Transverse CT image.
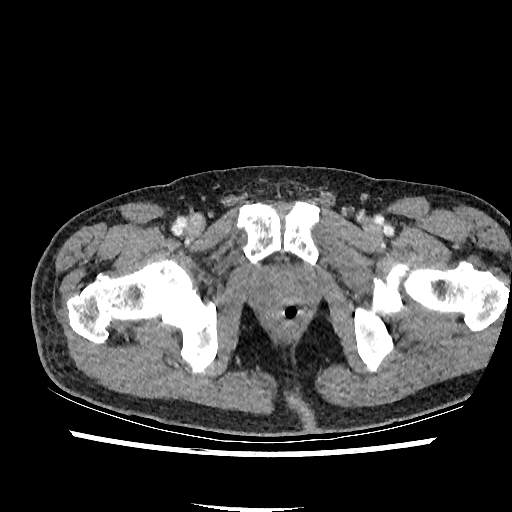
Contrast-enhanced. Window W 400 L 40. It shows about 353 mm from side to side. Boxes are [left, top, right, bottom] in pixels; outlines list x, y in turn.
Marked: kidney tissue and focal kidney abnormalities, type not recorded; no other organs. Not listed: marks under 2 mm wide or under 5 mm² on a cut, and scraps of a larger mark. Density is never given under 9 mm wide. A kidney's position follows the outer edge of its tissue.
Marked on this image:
This slice is about 21 cm below the level of the kidneys and shows no kidney.